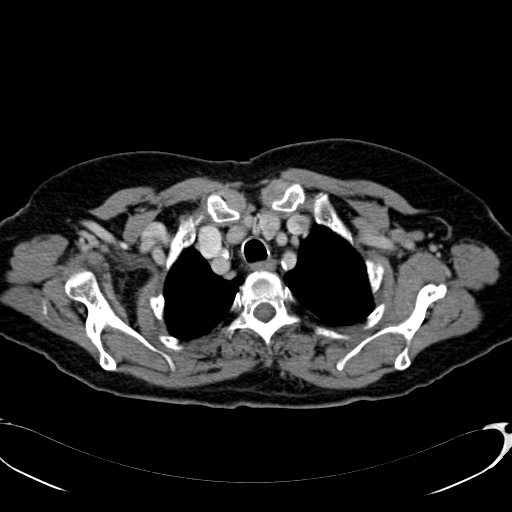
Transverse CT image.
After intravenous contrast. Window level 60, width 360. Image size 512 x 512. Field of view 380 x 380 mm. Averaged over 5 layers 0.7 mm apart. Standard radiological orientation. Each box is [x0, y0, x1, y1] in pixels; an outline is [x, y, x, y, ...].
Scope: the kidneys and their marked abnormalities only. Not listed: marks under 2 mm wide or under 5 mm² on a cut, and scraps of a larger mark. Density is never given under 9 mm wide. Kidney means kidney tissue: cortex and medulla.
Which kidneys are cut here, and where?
This slice is about 24 cm above the level of the kidneys and shows no kidney.
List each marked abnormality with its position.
None.